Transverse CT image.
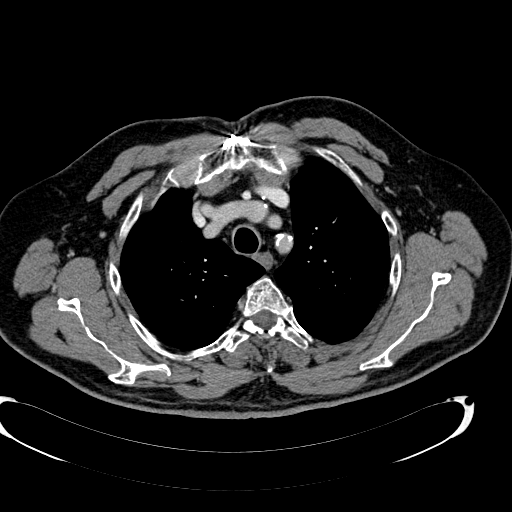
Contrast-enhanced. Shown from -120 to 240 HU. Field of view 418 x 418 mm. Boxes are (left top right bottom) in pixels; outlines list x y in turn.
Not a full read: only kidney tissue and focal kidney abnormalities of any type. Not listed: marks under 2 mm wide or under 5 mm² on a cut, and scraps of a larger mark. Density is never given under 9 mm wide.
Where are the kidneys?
This slice is about 22 cm above the level of the kidneys and shows no kidney.
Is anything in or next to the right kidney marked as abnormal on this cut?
No.
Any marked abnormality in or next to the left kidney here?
No.